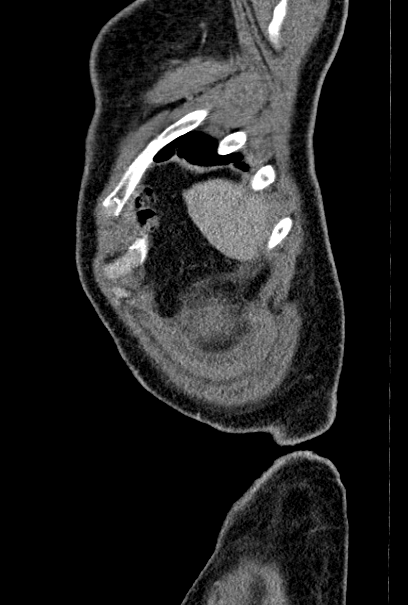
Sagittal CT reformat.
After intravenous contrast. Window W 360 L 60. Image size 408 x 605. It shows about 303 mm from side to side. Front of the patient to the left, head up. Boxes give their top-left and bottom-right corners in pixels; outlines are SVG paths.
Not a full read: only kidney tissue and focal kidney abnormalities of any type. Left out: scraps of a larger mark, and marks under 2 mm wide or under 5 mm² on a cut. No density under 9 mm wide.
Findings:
The left renal parenchyma is at x1=190 y1=308 x2=221 y2=333.
Focal lesion of the left kidney, 3.5 x 2.7 cm, outline M208 297H223L225 299V301L233 307V313L231 319V324L228 327H223L220 330L219 335L207 336L205 339H201L197 334L199 330L201 329L207 330L215 329L218 326L219 323V318L216 313L197 311V308L203 306L206 303Z; about 20 HU inside, close to the kidney tissue beside it (about 25 HU).